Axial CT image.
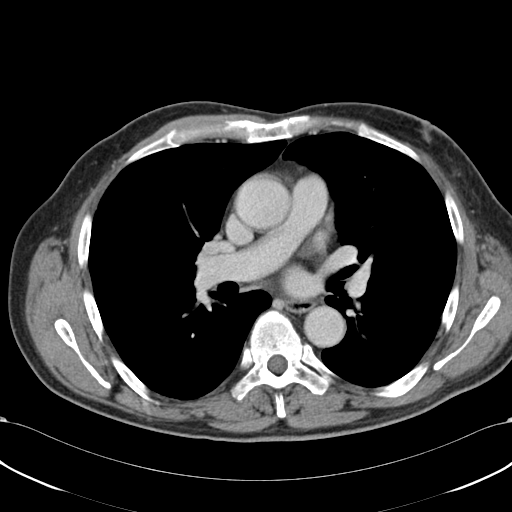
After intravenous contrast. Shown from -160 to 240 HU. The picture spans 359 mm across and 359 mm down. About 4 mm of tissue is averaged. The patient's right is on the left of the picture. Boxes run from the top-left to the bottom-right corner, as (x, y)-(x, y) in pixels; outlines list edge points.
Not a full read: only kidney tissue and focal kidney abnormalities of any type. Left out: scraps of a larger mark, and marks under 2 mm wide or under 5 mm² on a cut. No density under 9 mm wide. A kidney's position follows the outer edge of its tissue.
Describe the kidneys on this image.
The slice lies above the level of the kidneys, by about 16 cm; no kidney tissue is cut.